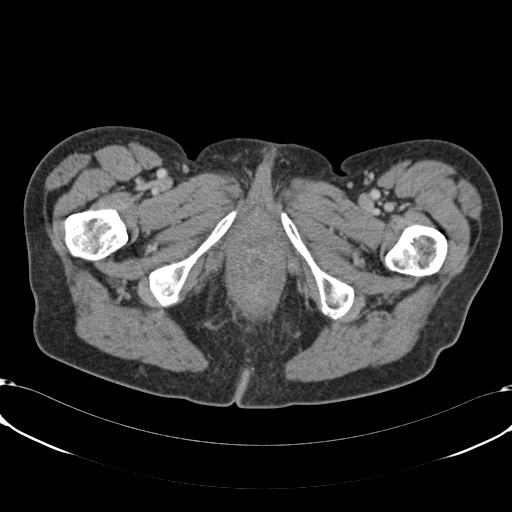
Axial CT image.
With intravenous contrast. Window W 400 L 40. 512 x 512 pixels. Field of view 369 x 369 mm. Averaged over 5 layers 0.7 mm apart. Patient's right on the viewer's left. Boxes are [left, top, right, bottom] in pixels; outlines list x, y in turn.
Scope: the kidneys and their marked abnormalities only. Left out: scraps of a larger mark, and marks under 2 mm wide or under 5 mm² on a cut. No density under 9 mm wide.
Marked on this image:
No kidney is on this slice, which lies roughly 21 cm below the level of the kidneys.